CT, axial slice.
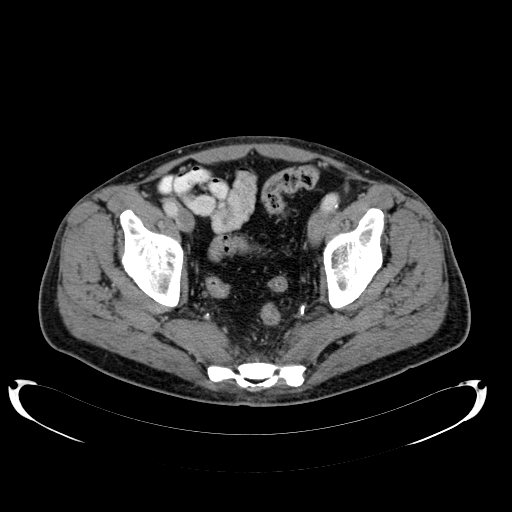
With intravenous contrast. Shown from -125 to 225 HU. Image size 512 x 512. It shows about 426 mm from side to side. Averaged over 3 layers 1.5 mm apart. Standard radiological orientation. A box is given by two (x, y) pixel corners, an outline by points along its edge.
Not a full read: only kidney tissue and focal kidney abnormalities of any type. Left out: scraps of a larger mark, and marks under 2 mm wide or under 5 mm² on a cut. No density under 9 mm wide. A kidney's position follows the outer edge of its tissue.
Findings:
This slice is roughly 12 cm below the level of the kidneys and shows no kidney.